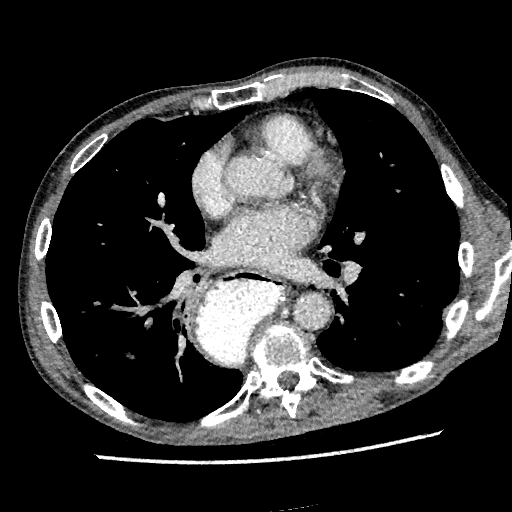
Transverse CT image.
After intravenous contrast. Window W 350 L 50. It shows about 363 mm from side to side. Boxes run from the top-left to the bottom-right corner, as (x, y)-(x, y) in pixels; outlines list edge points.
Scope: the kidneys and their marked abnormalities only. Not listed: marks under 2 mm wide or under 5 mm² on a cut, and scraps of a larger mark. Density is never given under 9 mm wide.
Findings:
The slice lies above the level of the kidneys, by roughly 7 cm; no kidney tissue is cut.